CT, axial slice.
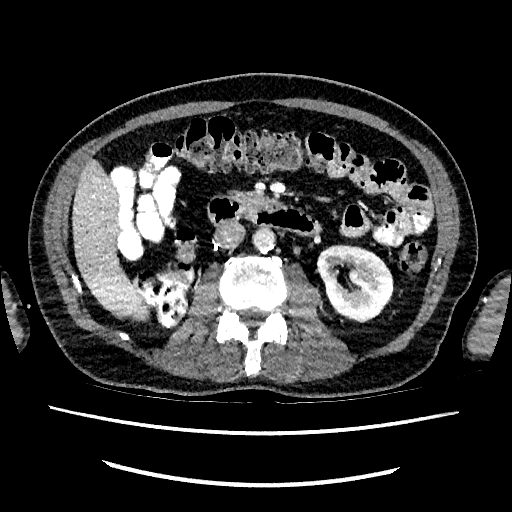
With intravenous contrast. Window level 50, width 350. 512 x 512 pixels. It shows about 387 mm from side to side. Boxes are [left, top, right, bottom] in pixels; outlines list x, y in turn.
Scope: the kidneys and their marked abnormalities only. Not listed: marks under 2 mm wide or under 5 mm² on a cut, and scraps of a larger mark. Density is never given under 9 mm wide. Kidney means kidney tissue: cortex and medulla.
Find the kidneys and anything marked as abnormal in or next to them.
The right renal fossa holds no kidney. Left kidney tissue: outline [331, 246, 361, 247, 362, 249, 368, 250, 371, 253, 377, 255, 388, 267, 390, 276, 392, 277, 392, 294, 390, 295, 388, 302, 386, 303, 380, 314, 378, 314, 374, 318, 365, 321, 347, 318, 346, 316, 340, 314, 332, 306, 331, 301, 328, 299, 327, 292, 325, 291, 324, 281, 320, 277, 318, 270, 318, 259, 321, 251].
The left kidney shows no marked focal lesion here.